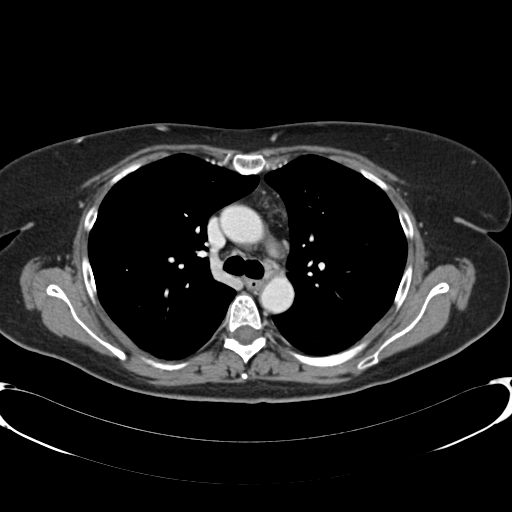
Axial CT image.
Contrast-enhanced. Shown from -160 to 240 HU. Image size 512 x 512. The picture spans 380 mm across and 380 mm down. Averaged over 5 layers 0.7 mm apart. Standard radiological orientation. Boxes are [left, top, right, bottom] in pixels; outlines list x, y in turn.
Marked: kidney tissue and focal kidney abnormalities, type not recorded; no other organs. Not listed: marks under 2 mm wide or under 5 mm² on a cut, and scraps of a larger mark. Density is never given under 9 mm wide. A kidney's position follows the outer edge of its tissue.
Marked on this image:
This slice is about 18 cm above the level of the kidney and shows no kidney.